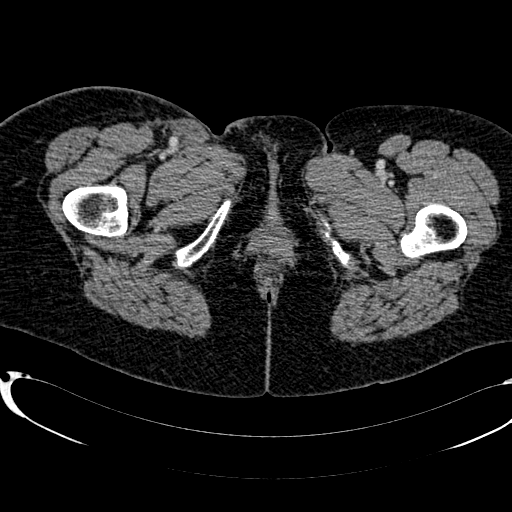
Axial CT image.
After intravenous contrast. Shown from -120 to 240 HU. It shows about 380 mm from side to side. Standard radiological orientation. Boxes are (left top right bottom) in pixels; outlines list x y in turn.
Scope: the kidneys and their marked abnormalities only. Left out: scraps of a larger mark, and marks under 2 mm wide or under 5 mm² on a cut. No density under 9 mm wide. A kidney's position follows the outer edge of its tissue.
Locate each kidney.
No kidney is on this slice, which lies about 20 cm below the level of the kidneys.
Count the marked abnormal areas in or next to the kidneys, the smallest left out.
None.